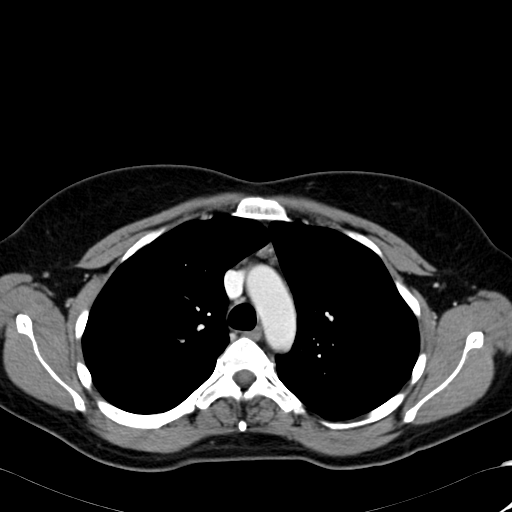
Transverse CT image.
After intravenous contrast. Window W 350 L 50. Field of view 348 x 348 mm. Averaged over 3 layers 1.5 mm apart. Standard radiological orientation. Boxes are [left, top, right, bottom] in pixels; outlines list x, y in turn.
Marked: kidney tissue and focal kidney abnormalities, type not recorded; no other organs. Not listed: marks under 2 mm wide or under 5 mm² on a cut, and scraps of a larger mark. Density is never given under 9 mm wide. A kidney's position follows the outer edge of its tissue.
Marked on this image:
This slice is roughly 18 cm above the level of the kidneys and shows no kidney.